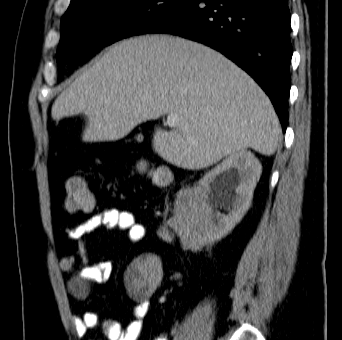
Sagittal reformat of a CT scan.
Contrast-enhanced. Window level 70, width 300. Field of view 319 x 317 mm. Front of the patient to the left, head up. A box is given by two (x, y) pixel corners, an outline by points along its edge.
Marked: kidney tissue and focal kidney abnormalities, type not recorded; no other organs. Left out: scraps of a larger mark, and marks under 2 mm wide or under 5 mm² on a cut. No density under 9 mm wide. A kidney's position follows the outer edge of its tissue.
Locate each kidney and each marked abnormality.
Right kidney tissue: in three parts, (168, 210)-(183, 227), outline (171, 226) (182, 228) (183, 229) (181, 232) (182, 233) (191, 234) (194, 237) (195, 243) (182, 244) (177, 233) and outline (240, 151) (247, 151) (252, 153) (262, 166) (262, 172) (254, 189) (248, 210) (244, 217) (240, 220) (239, 224) (236, 225) (230, 232) (213, 245) (197, 251) (199, 247) (198, 244) (202, 243) (200, 240) (206, 241) (213, 235) (210, 221) (211, 216) (209, 214) (198, 213) (211, 210) (212, 214) (216, 218) (219, 218) (231, 212) (233, 206) (232, 201) (236, 194) (239, 183) (239, 177) (235, 171) (226, 171) (224, 174) (217, 174) (209, 186) (209, 190) (206, 196) (201, 198) (204, 200) (200, 201) (198, 204) (195, 204) (191, 199) (196, 198) (188, 196) (187, 192) (184, 189) (195, 187) (203, 176) (214, 169) (230, 154).
The right kidney has an abnormality of 56 x 37 mm, anterior part, outline (178, 191) (187, 191) (187, 194) (189, 196) (197, 197) (192, 199) (195, 204) (197, 204) (197, 202) (202, 201) (203, 200) (201, 197) (206, 197) (205, 199) (209, 210) (200, 211) (198, 212) (201, 214) (210, 214) (213, 237) (206, 242) (200, 244) (198, 246) (200, 248) (198, 249) (186, 249) (183, 245) (186, 243) (193, 243) (195, 241) (193, 238) (194, 238) (191, 236) (190, 240) (186, 241) (186, 237) (188, 235) (192, 235) (192, 234) (181, 233) (183, 230) (181, 228) (173, 227) (174, 220) (176, 224) (181, 222) (178, 220) (181, 214) (174, 213) (171, 211) (174, 208) (173, 201) (177, 198) (177, 196) (184, 194); attenuation near 65 HU, close to the kidney tissue beside it (about 55 HU).